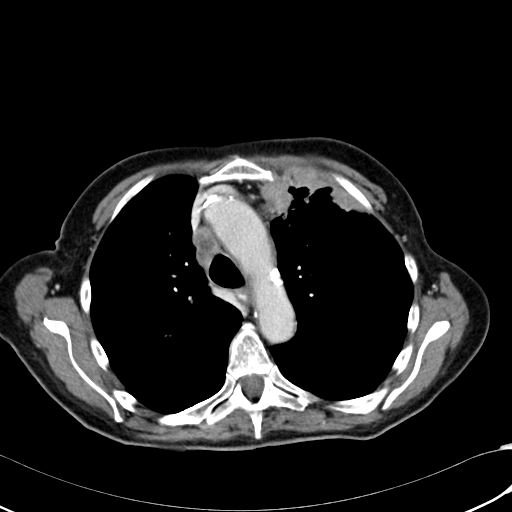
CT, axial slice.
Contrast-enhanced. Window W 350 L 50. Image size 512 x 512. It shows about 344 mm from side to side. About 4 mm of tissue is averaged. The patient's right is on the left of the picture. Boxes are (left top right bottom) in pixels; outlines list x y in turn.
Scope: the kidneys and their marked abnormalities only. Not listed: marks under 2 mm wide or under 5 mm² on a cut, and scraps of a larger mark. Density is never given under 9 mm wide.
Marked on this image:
The slice lies above the level of the kidneys, by roughly 16 cm; no kidney tissue is cut.